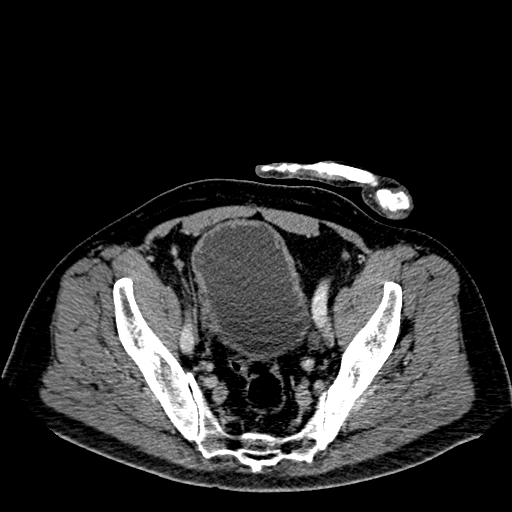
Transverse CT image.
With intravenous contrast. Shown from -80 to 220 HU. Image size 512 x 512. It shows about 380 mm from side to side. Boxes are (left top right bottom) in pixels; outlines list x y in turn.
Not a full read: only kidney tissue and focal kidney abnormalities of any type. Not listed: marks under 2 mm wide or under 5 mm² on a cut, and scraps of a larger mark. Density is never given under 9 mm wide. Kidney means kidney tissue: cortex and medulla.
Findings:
The slice lies below the level of the kidney, by about 11 cm; no kidney tissue is cut.